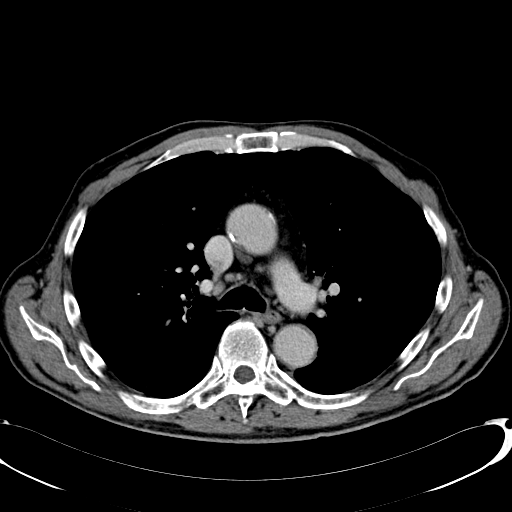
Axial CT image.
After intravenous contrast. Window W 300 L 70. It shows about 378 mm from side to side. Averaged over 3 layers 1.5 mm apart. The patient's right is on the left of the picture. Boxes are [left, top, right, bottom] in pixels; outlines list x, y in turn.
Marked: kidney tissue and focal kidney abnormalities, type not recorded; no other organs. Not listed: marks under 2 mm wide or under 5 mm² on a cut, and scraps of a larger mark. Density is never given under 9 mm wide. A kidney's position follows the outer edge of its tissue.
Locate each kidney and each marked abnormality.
The slice lies above the level of the kidneys, by about 19 cm; no kidney tissue is cut.